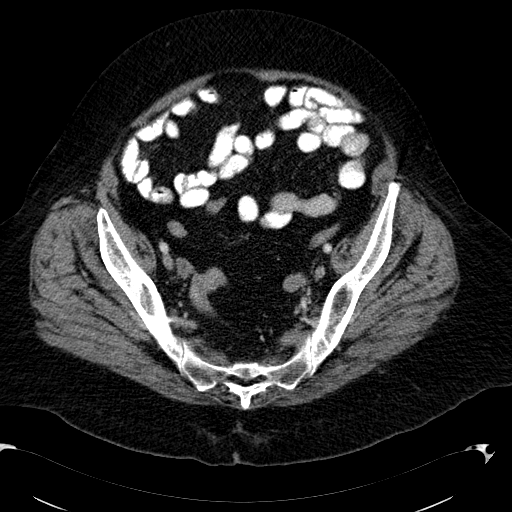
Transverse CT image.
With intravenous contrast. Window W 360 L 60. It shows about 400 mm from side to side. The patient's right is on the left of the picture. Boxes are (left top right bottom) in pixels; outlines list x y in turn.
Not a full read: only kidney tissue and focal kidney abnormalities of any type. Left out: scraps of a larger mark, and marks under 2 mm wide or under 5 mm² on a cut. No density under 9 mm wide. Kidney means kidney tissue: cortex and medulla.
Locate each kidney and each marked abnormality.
No kidney is on this slice, which lies about 11 cm below the level of the kidneys.